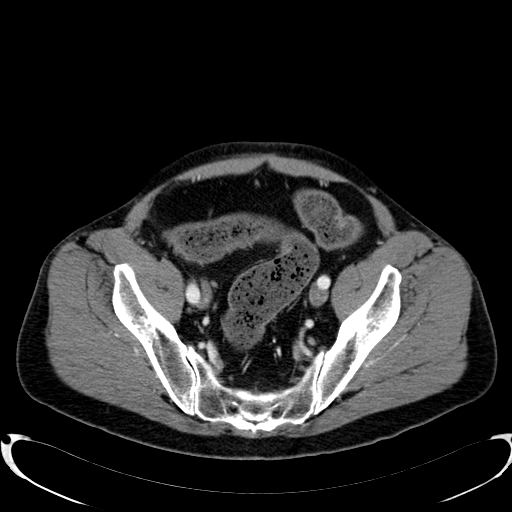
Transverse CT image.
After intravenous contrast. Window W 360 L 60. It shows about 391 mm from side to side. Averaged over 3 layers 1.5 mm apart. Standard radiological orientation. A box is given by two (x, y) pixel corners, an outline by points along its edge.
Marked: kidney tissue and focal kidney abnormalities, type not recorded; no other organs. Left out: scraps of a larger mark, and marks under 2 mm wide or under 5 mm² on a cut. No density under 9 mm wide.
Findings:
The slice lies below the level of the kidney, by about 10 cm; no kidney tissue is cut.